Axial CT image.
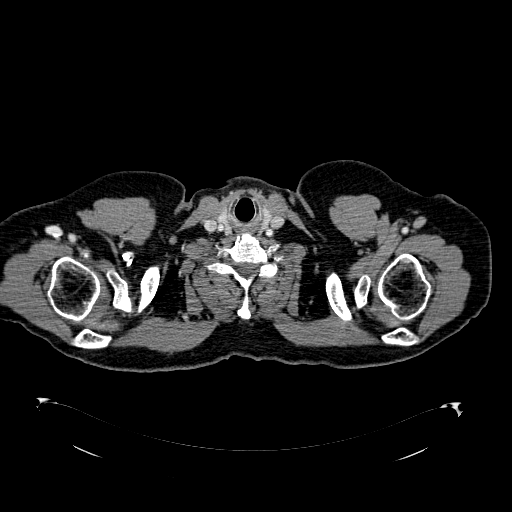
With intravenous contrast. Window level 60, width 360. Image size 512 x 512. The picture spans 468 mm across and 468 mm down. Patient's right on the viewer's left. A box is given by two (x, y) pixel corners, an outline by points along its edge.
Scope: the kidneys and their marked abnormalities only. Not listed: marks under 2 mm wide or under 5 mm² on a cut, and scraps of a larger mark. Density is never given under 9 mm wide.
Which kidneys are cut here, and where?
The slice lies above the level of the kidneys, by roughly 29 cm; no kidney tissue is cut.
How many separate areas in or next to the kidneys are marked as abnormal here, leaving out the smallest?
None.